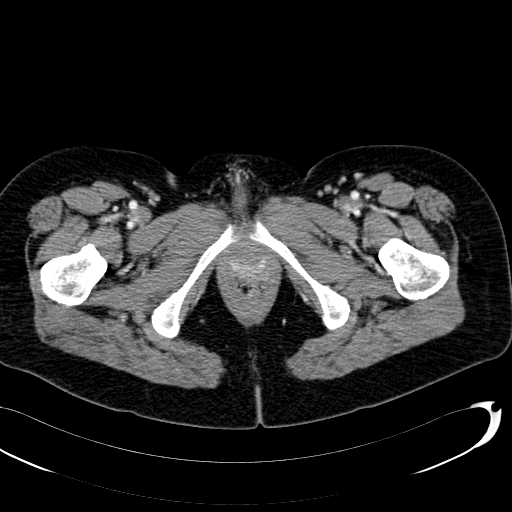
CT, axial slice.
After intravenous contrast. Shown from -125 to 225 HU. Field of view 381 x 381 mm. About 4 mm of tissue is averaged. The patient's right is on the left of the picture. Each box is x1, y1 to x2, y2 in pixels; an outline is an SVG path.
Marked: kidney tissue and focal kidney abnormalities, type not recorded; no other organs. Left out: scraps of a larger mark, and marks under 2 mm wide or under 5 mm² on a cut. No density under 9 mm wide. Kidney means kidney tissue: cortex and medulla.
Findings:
No kidney is on this slice, which lies about 19 cm below the level of the kidneys.